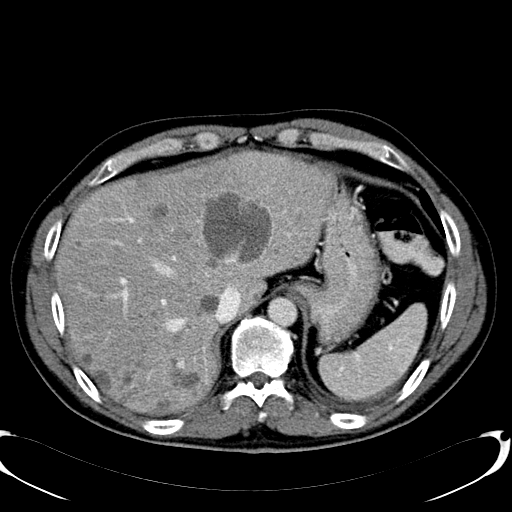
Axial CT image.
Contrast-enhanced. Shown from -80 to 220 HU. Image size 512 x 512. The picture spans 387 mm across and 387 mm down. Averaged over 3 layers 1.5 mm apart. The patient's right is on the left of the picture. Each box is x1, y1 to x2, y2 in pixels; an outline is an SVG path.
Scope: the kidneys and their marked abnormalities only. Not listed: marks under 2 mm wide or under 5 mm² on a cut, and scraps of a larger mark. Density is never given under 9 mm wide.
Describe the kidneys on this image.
No kidney is on this slice, which lies roughly 3 cm above the level of the kidney.